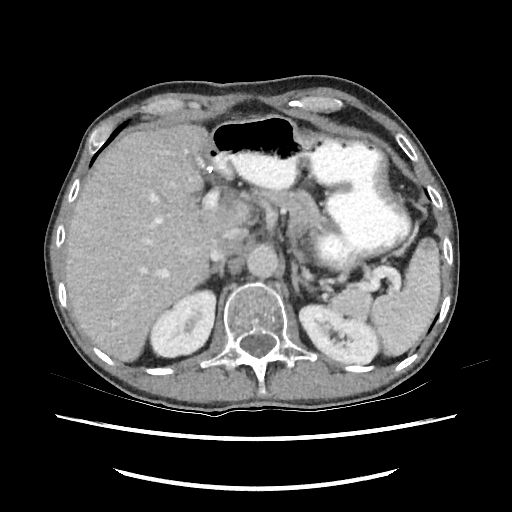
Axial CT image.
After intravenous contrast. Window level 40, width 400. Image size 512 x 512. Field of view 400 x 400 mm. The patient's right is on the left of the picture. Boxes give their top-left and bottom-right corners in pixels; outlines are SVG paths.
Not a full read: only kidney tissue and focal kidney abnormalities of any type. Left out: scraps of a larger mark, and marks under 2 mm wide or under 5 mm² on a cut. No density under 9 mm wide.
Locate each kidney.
Right kidney x1=151 y1=289 x2=218 y2=359; the slice crosses its upper pole. Left kidney x1=297 y1=305 x2=381 y2=367; the slice crosses its upper pole.
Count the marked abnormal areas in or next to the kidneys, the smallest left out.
None.
No abnormality is recorded in either kidney on this cut.